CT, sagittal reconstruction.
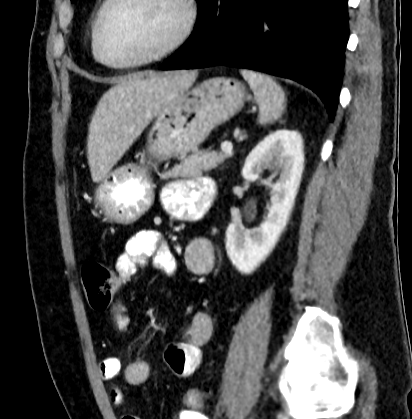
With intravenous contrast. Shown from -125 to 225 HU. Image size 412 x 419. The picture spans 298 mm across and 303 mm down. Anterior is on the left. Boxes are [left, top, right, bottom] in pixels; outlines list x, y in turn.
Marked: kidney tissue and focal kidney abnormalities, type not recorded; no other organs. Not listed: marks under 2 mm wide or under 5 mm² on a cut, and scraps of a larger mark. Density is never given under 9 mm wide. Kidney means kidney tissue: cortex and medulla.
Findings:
Left kidney tissue: [224, 127, 305, 274].
No focal abnormality is marked in the left kidney on this image.